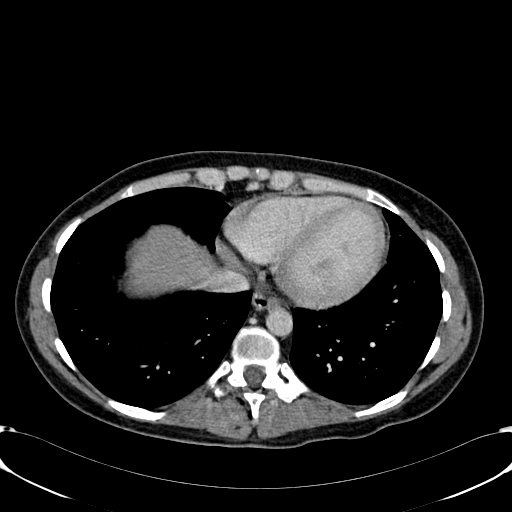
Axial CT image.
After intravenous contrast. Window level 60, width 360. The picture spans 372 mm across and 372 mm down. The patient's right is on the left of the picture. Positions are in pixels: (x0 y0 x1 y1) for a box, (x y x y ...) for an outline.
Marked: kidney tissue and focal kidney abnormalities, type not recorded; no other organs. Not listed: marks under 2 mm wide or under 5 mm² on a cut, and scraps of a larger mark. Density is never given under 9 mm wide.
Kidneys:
No kidney is on this slice, which lies roughly 4 cm above the level of the kidneys.